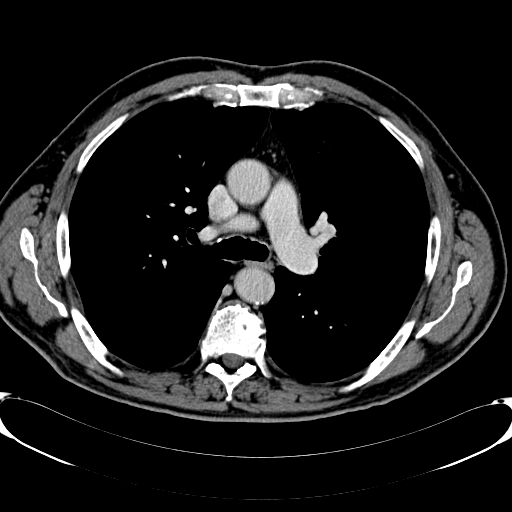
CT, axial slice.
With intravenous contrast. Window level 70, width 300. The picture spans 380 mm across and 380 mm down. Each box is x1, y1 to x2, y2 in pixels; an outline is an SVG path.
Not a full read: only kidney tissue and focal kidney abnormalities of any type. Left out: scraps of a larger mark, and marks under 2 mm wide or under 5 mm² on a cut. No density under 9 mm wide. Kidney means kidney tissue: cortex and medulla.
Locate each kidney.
No kidney is on this slice, which lies roughly 17 cm above the level of the kidneys.
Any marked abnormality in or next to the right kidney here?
No.
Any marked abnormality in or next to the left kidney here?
No.